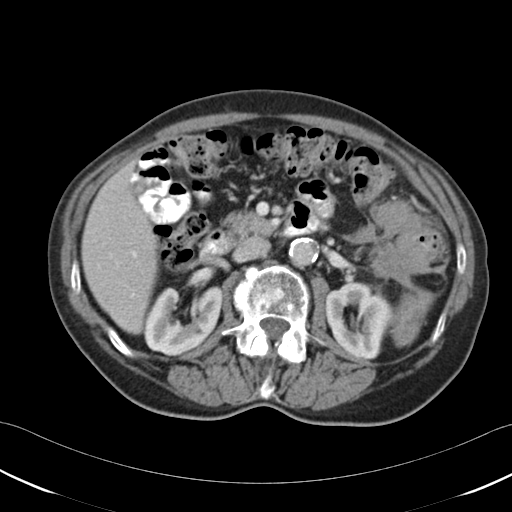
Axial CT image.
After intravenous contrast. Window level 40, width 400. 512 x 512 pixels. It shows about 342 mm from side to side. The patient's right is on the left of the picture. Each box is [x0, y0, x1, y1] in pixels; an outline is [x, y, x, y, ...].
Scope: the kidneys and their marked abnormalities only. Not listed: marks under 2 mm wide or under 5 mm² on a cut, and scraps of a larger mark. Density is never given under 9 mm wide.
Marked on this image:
Right kidney tissue: [143, 285, 224, 358]. Left kidney [324, 281, 391, 362].
- Right renal abnormality, at [195, 328, 202, 335]; smaller than 5 mm in this plane.
No focal abnormality is marked in the left kidney on this image.